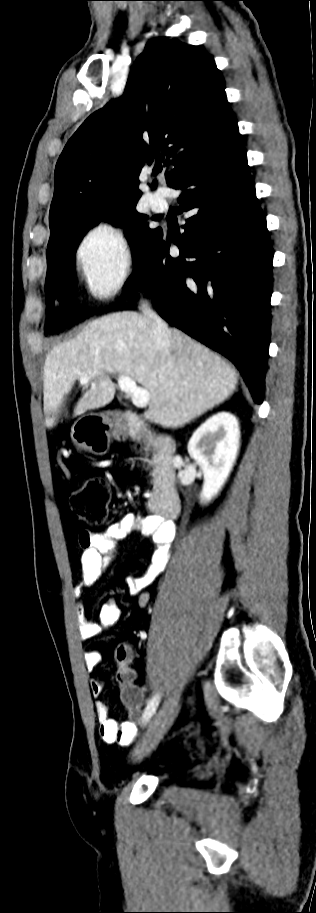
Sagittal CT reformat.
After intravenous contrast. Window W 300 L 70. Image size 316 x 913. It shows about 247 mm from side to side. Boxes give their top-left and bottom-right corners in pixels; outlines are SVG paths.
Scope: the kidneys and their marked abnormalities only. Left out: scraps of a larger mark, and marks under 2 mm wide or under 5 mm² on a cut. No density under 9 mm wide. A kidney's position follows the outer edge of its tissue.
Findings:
Right kidney tissue: x1=186 y1=409 x2=242 y2=504.
No focal abnormality is marked in the right kidney on this image.